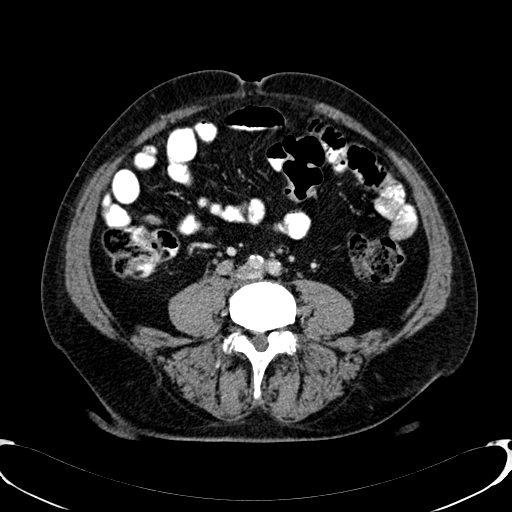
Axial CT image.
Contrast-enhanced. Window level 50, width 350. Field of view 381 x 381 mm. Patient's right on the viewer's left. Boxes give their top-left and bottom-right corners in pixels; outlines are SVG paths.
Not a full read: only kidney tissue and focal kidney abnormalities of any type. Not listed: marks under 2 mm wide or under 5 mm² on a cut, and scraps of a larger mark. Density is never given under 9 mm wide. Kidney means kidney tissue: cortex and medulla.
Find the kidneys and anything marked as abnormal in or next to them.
No kidney is on this slice, which lies about 3 cm below the level of the kidneys.